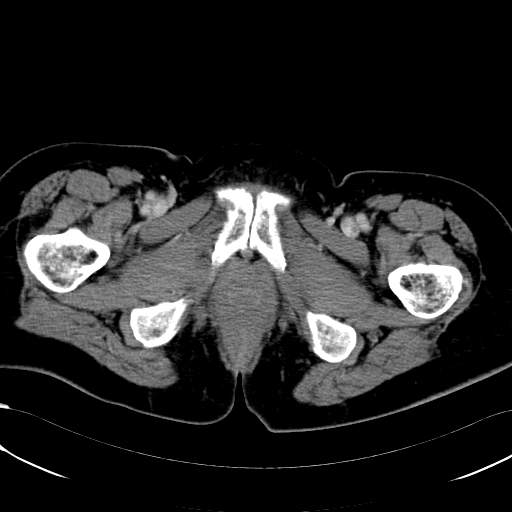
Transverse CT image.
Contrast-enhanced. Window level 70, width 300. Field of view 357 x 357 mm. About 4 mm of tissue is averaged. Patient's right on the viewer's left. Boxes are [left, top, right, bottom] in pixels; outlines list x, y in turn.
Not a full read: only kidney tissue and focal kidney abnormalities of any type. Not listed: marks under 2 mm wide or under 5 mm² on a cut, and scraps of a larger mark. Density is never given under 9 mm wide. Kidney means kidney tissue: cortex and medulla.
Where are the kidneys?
The slice lies below the level of the kidneys, by roughly 17 cm; no kidney tissue is cut.
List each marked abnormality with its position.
None.